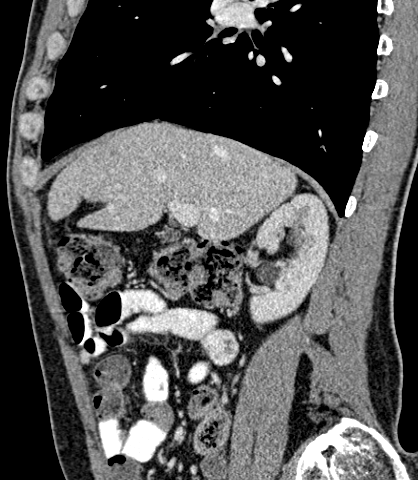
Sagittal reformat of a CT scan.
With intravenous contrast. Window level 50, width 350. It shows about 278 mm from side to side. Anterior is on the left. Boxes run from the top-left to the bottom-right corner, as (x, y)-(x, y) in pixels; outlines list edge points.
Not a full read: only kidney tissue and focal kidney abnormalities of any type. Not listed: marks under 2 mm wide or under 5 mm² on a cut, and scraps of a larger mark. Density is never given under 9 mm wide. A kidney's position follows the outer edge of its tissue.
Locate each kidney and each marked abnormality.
Right kidney tissue: outline (303, 193) (312, 195) (324, 205) (326, 217) (328, 219) (328, 247) (326, 250) (322, 269) (319, 273) (316, 282) (311, 286) (307, 294) (299, 304) (284, 315) (276, 316) (274, 318) (261, 322) (254, 318) (253, 311) (251, 308) (253, 297) (257, 291) (273, 291) (275, 289) (275, 284) (280, 276) (283, 264) (295, 254) (299, 247) (299, 244) (298, 237) (290, 228) (287, 228) (284, 231) (283, 238) (278, 244) (278, 248) (274, 252) (269, 252) (265, 249) (260, 249) (256, 245) (256, 235) (265, 219) (273, 211) (287, 203) (292, 198).
The right kidney shows no marked lesion here.